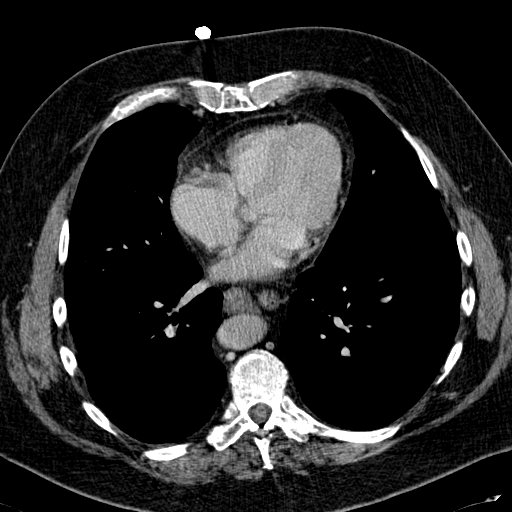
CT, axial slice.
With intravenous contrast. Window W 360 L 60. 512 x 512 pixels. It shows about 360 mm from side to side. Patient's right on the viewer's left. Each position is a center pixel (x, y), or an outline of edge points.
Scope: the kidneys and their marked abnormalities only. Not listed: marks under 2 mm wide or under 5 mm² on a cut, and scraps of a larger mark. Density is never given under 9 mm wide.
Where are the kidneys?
No kidney is on this slice, which lies roughly 10 cm above the level of the kidneys.
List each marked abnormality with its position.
None.